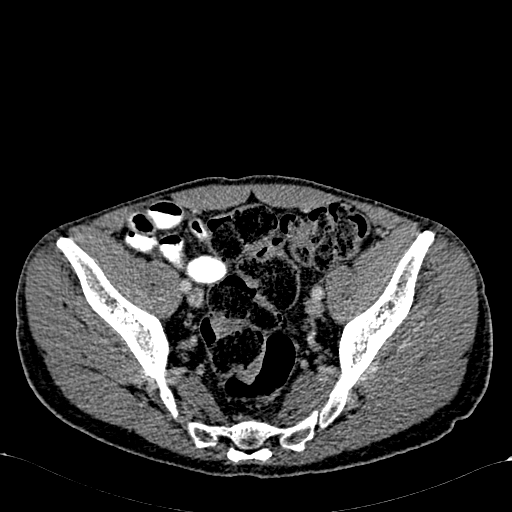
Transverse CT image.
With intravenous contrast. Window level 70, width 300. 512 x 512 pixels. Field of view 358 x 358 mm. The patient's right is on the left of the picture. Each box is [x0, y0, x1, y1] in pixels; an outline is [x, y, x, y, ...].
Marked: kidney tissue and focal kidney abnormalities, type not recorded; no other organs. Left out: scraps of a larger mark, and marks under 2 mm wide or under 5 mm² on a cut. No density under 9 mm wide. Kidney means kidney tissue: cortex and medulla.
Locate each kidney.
The slice lies below the level of the kidney, by roughly 11 cm; no kidney tissue is cut.
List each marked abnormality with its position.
None.